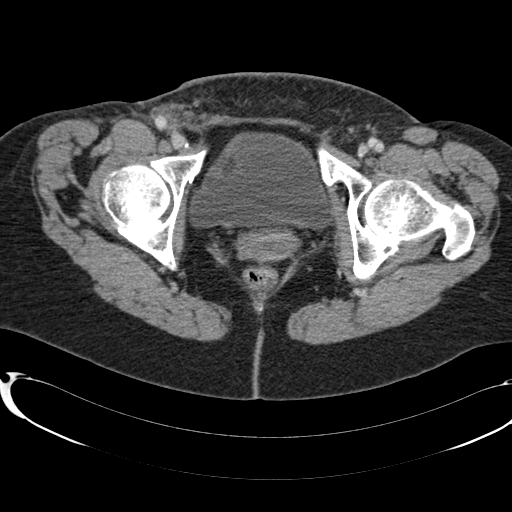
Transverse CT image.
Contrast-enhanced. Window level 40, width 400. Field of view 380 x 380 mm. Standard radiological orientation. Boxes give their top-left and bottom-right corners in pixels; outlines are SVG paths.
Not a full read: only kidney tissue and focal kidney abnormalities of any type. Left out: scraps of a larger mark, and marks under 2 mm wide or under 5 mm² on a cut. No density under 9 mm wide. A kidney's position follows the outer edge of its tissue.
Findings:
The slice lies below the level of the kidneys, by roughly 14 cm; no kidney tissue is cut.